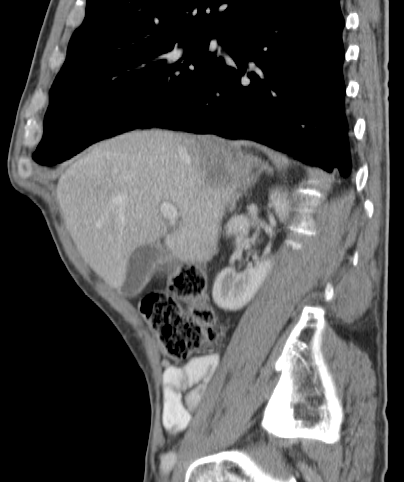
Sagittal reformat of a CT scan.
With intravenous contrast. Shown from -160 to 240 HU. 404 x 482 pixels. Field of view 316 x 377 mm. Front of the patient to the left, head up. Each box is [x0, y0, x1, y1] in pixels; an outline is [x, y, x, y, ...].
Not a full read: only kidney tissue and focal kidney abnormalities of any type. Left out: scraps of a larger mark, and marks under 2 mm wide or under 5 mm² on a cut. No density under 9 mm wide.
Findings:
Right kidney tissue: in two parts, outline [270, 255, 273, 257, 272, 268, 263, 284, 248, 304, 237, 311, 226, 311, 217, 306, 213, 299, 213, 285, 214, 281, 222, 269, 232, 265, 234, 266, 237, 272, 240, 272, 248, 265, 252, 265, 256, 260, 261, 260] and outline [274, 190, 280, 190, 282, 196, 286, 202, 287, 211, 285, 215, 278, 215, 275, 209, 271, 205, 271, 195].
No focal abnormality is marked in the right kidney on this image.